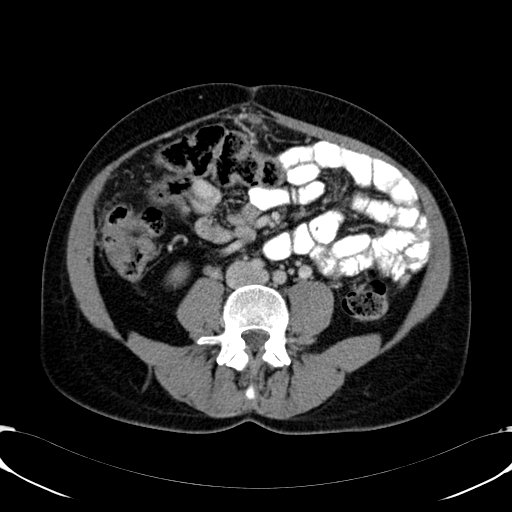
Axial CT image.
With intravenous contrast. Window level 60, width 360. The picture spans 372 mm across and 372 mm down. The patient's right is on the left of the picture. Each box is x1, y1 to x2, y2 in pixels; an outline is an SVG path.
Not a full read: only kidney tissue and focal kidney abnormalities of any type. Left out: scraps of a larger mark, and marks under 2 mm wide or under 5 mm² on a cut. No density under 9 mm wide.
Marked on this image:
Right kidney tissue: x1=167 y1=259 x2=190 y2=286; the slice crosses its lower pole. No left kidney on this image.
No focal abnormality is marked in the right kidney on this image.